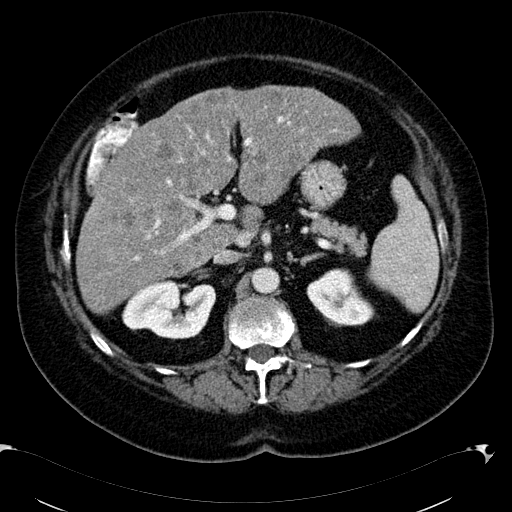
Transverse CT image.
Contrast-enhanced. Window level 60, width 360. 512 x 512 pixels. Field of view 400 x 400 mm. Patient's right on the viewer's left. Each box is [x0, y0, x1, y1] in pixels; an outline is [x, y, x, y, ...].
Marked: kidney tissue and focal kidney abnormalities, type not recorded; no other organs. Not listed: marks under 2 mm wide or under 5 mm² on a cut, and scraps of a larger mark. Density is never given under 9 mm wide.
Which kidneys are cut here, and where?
Right kidney tissue: [122, 281, 218, 341]. Left kidney [305, 268, 373, 327], cut through its upper pole.
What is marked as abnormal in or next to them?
No focal abnormality is marked in either kidney on this image.